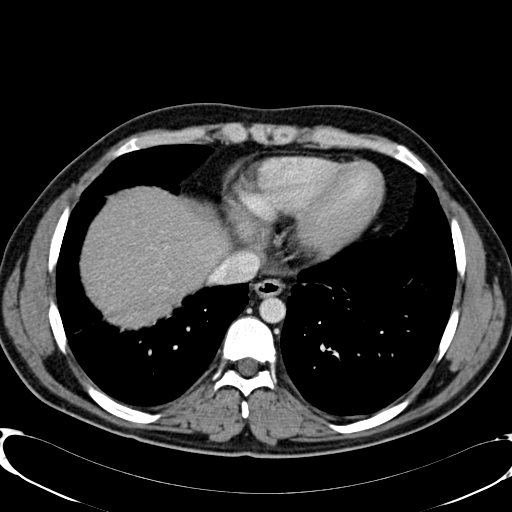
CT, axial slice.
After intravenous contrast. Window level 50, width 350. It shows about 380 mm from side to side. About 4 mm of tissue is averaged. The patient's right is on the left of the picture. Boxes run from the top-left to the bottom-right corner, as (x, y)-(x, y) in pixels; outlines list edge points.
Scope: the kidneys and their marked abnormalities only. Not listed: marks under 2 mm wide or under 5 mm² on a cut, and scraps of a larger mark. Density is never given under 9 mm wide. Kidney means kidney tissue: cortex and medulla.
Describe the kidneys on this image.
No kidney is on this slice, which lies about 6 cm above the level of the kidneys.